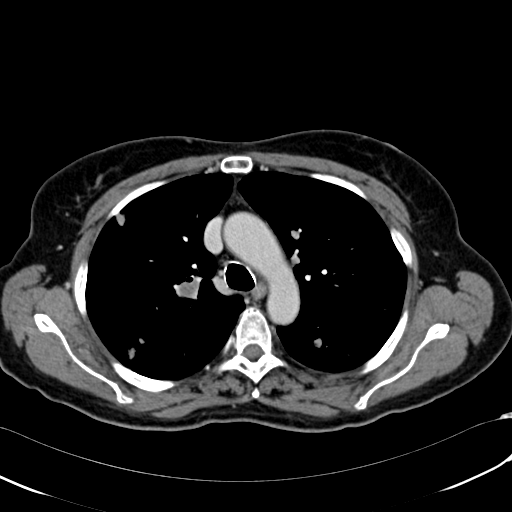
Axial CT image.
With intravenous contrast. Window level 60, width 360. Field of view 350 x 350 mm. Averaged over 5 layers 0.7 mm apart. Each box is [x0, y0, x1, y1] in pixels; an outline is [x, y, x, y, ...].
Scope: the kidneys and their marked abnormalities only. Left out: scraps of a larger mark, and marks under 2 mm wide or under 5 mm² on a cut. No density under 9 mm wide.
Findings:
The slice lies above the level of the kidneys, by roughly 19 cm; no kidney tissue is cut.